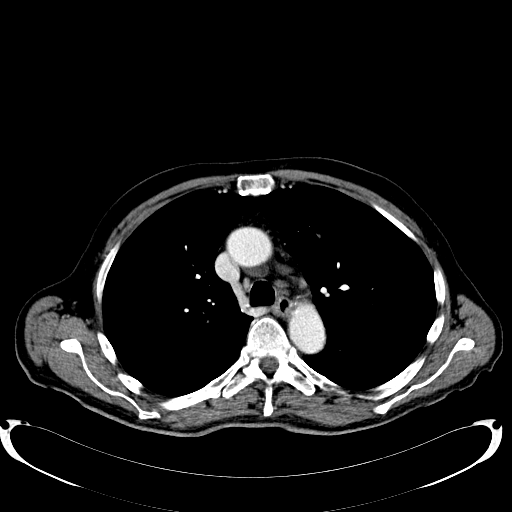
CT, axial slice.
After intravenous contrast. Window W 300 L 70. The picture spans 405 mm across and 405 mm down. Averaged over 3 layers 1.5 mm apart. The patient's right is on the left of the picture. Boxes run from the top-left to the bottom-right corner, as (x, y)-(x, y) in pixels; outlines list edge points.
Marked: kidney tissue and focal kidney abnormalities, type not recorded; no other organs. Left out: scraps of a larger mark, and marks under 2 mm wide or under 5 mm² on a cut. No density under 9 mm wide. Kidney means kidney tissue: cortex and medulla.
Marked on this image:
No kidney is on this slice, which lies about 20 cm above the level of the kidney.